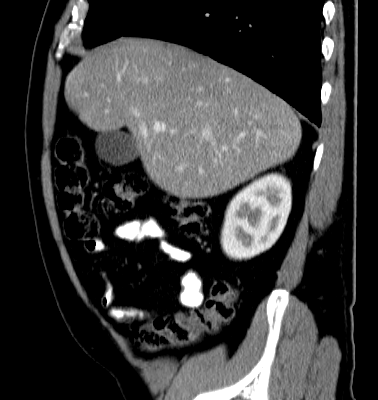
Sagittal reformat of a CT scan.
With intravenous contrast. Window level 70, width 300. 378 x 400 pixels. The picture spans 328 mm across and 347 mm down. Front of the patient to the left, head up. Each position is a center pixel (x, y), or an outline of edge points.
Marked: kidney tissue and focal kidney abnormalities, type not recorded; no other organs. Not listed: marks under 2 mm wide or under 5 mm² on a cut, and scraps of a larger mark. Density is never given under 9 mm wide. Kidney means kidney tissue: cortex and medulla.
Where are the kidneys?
Right kidney tissue: outline (269, 173) (280, 173) (283, 175) (289, 180) (292, 189) (292, 207) (287, 222) (284, 226) (283, 232) (275, 244) (269, 250) (253, 258) (246, 260) (233, 260) (227, 256) (221, 246) (221, 230) (228, 205) (232, 199) (250, 182).
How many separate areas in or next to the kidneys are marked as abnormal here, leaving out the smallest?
None.
No focal abnormality is recorded in the right kidney on this cut.